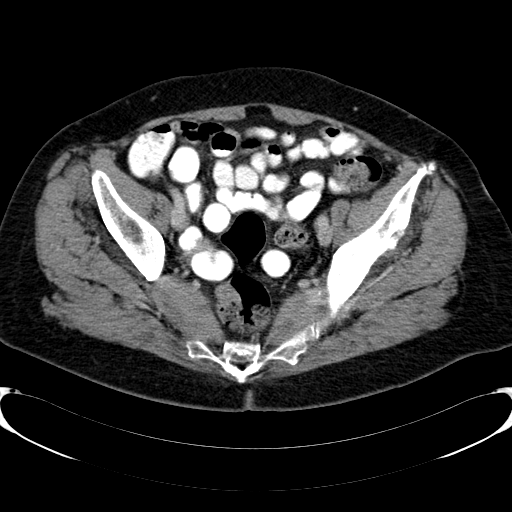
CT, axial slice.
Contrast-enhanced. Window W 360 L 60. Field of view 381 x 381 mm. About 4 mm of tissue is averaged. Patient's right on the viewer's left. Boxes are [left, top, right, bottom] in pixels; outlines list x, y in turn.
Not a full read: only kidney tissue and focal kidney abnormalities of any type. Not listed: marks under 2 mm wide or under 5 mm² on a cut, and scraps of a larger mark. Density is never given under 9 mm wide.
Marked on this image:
This slice is about 8 cm below the level of the kidneys and shows no kidney.